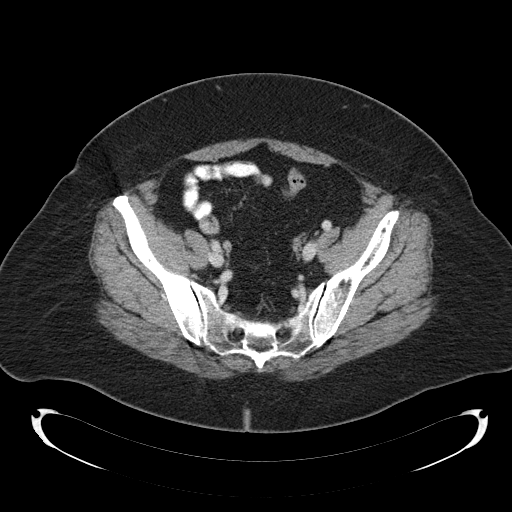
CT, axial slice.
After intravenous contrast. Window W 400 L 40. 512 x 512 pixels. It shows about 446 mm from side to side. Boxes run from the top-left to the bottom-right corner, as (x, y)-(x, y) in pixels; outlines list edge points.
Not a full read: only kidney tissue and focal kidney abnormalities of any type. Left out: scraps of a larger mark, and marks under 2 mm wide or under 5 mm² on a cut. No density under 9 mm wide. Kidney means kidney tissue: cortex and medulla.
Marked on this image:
This slice is about 9 cm below the level of the kidneys and shows no kidney.